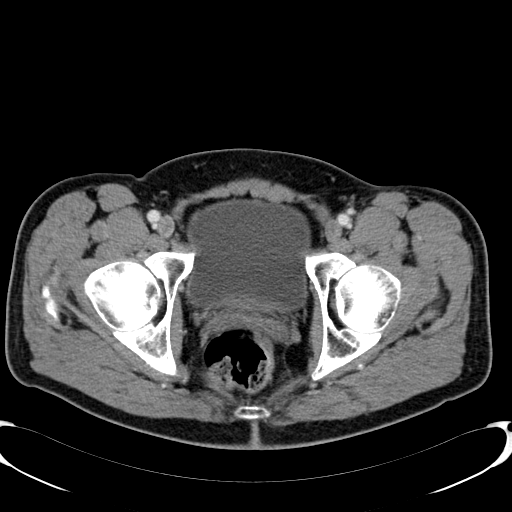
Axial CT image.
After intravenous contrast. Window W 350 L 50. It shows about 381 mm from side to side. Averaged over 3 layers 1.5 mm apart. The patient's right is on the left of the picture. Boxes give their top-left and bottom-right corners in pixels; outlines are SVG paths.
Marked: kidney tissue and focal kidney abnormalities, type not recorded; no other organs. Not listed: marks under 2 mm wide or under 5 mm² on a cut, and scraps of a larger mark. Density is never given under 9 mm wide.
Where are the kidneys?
This slice is roughly 20 cm below the level of the kidneys and shows no kidney.
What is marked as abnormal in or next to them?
None.